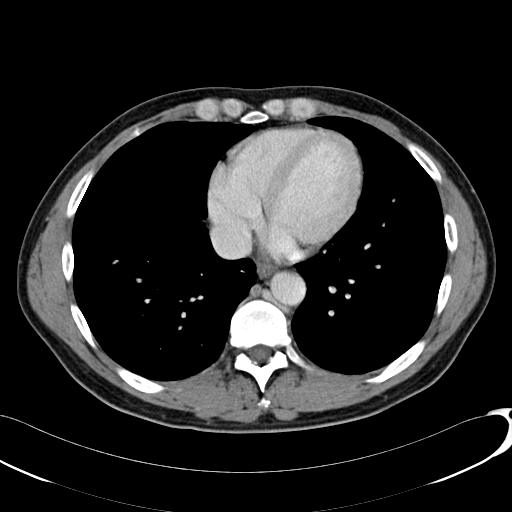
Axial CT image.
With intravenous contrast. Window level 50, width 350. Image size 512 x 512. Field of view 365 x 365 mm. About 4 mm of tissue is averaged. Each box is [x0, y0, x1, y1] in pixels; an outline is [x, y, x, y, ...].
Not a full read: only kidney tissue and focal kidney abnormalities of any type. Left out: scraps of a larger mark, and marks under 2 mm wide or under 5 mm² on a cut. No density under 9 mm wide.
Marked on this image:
No kidney is on this slice, which lies about 9 cm above the level of the kidneys.